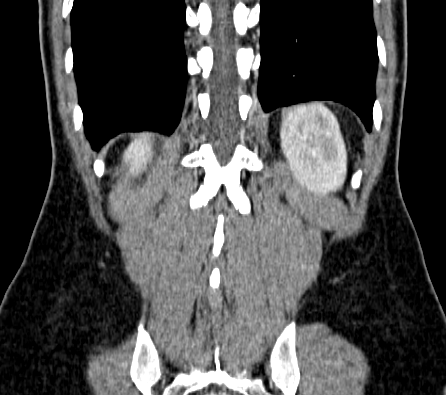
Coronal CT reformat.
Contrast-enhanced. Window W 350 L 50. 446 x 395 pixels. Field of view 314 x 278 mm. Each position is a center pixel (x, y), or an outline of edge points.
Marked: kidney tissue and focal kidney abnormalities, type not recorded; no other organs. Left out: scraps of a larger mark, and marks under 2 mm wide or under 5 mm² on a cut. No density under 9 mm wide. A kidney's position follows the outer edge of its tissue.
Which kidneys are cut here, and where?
Right kidney tissue: outline (141, 134) (147, 134) (151, 137) (152, 151) (146, 168) (143, 171) (138, 171) (134, 173) (128, 168) (128, 165) (124, 158) (124, 154) (125, 151) (128, 148) (129, 144) (132, 141) (132, 139) (134, 139). Left kidney tissue: outline (303, 105) (322, 105) (330, 109) (340, 126) (340, 131) (346, 151) (347, 173) (344, 180) (344, 185) (335, 194) (330, 194) (328, 196) (316, 196) (314, 194) (310, 194) (301, 186) (298, 185) (291, 172) (284, 151) (281, 147) (281, 124) (286, 118) (290, 109) (297, 109).
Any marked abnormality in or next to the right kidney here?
No. No focal lesion is recorded in the right kidney on this cut.
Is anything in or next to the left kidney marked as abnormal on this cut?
No. The left kidney shows no marked focal lesion here.